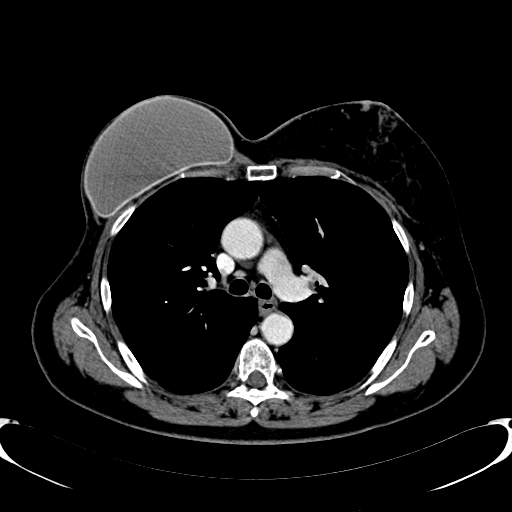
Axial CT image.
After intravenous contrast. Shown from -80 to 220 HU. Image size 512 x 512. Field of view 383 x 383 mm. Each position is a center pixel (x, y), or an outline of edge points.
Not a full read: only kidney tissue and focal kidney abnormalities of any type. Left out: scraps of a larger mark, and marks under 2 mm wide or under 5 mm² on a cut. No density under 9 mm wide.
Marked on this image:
This slice is about 17 cm above the level of the kidneys and shows no kidney.